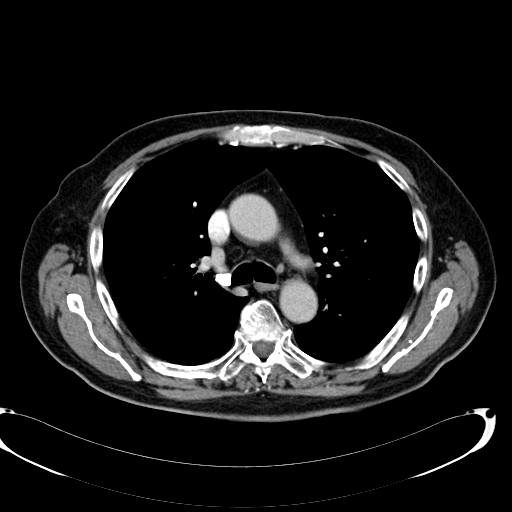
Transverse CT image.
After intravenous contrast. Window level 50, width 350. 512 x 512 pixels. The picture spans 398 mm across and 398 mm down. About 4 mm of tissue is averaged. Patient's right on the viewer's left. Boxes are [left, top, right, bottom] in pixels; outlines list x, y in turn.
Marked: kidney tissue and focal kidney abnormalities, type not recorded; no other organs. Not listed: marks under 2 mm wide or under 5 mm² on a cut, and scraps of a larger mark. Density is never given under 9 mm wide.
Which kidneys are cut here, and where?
The slice lies above the level of the kidneys, by about 17 cm; no kidney tissue is cut.
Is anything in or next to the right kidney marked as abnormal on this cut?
No.
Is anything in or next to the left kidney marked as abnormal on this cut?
No.